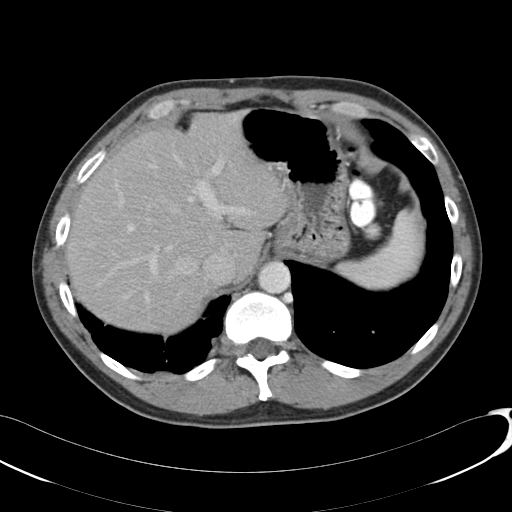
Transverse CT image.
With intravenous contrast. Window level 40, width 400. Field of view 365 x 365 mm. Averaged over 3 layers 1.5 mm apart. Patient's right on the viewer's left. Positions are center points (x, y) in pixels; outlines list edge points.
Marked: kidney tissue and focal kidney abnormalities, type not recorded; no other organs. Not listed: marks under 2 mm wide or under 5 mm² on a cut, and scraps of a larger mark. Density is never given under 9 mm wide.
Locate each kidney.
No kidney is on this slice, which lies roughly 3 cm above the level of the kidneys.
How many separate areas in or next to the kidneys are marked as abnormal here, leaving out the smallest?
None.